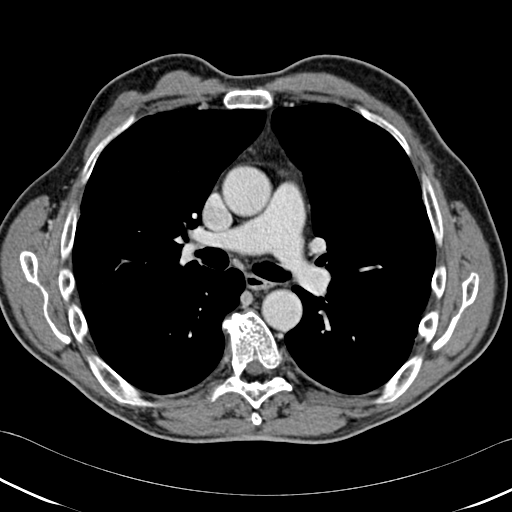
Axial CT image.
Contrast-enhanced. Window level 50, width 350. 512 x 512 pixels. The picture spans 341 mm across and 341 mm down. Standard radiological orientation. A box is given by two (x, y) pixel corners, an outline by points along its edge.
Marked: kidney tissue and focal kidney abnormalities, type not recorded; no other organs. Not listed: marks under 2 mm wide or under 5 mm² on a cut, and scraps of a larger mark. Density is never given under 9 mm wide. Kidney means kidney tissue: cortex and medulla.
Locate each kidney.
No kidney is on this slice, which lies roughly 14 cm above the level of the kidneys.
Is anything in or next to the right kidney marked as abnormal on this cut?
No.
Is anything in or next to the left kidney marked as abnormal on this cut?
No.